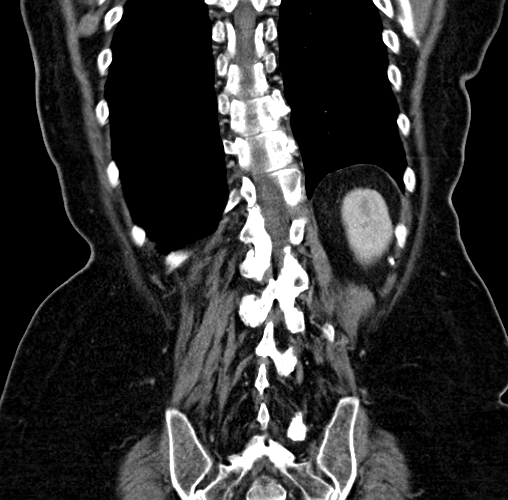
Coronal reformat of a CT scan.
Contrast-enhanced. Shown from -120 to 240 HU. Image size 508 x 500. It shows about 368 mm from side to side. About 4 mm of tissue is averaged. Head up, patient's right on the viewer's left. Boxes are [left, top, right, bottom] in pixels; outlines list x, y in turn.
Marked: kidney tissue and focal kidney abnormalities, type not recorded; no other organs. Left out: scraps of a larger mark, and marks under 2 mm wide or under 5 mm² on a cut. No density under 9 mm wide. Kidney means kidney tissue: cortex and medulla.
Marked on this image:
No right kidney on this image. The left renal parenchyma is at [339, 186, 395, 267].
No focal abnormality is marked in the left kidney on this image.